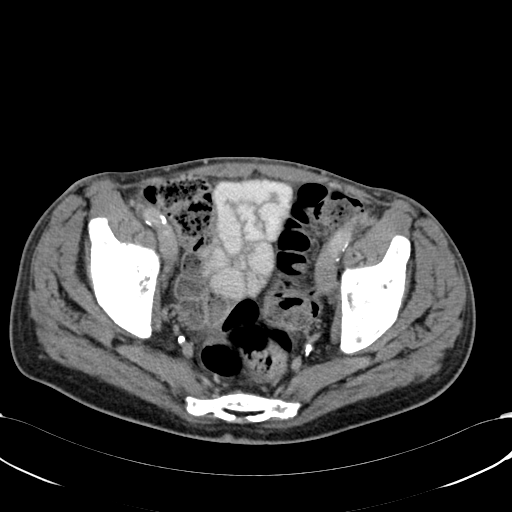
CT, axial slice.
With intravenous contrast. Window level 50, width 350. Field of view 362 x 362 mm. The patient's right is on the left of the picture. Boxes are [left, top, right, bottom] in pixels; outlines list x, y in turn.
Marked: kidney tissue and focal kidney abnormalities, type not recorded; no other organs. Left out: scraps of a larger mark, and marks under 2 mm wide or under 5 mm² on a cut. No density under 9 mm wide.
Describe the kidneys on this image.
This slice is roughly 12 cm below the level of the kidneys and shows no kidney.